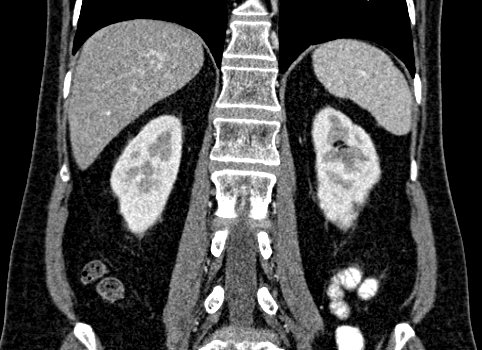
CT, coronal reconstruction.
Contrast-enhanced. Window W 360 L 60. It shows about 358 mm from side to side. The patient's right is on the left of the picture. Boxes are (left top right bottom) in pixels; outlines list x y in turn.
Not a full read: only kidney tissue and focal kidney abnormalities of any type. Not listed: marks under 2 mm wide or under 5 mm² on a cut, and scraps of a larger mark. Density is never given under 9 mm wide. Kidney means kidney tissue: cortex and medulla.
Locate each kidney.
The right renal parenchyma is at (109 113 185 237). Left kidney (309 105 383 232).
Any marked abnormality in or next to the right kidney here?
No. The right kidney shows no marked focal lesion here.
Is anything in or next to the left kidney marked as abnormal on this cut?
No. The left kidney shows no marked focal lesion here.